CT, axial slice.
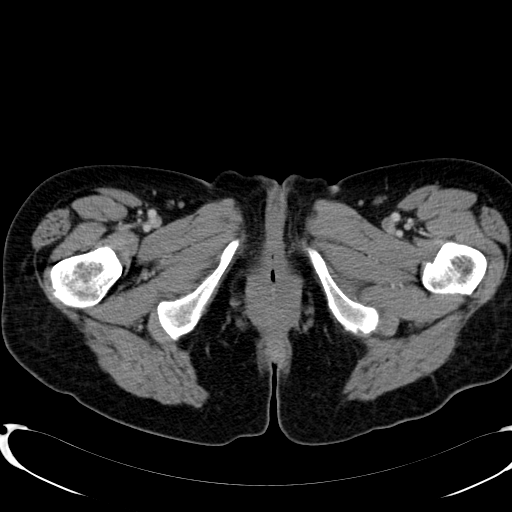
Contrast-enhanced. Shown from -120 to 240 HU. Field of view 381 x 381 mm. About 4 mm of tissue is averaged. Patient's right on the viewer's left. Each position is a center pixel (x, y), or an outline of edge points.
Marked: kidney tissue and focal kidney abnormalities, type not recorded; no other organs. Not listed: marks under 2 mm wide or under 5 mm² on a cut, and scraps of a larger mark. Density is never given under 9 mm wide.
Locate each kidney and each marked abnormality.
No kidney is on this slice, which lies about 21 cm below the level of the kidneys.